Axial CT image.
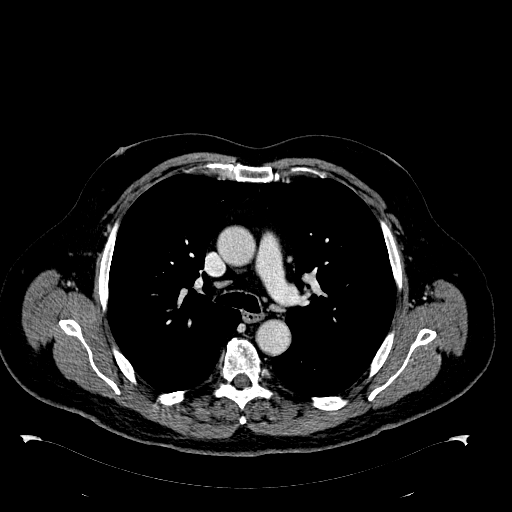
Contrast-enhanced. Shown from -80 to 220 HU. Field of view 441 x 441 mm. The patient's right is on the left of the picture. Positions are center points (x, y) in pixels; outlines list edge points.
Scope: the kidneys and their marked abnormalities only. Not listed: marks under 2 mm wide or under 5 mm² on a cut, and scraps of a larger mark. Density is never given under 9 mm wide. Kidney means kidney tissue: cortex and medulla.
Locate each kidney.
The slice lies above the level of the kidneys, by roughly 14 cm; no kidney tissue is cut.
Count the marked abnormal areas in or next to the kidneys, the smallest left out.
None.